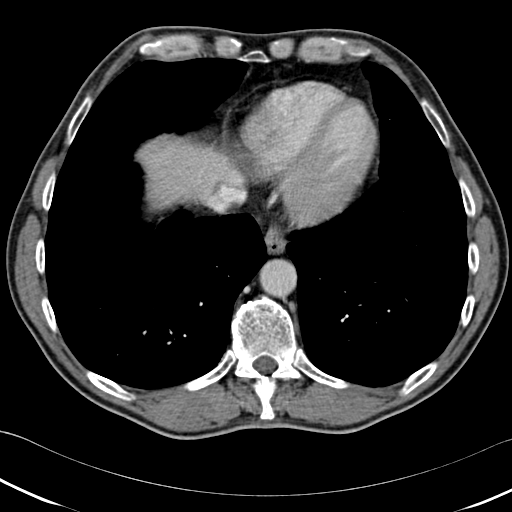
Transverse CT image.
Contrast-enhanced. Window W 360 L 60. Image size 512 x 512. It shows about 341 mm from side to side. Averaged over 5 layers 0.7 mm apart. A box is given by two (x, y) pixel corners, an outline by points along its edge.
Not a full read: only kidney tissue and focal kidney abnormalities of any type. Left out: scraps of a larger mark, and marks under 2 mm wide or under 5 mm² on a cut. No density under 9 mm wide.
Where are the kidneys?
No kidney is on this slice, which lies about 4 cm above the level of the kidneys.
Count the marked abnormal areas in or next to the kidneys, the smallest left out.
None.